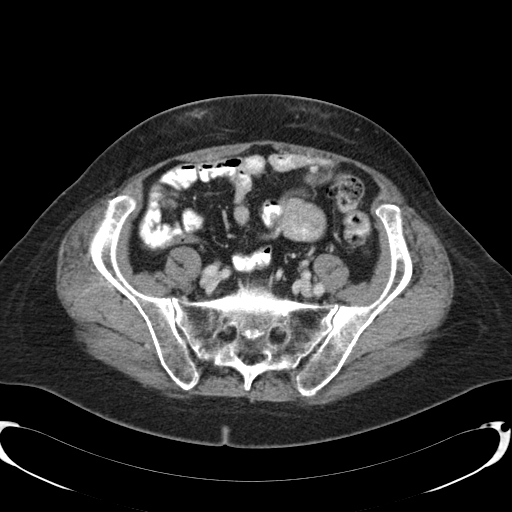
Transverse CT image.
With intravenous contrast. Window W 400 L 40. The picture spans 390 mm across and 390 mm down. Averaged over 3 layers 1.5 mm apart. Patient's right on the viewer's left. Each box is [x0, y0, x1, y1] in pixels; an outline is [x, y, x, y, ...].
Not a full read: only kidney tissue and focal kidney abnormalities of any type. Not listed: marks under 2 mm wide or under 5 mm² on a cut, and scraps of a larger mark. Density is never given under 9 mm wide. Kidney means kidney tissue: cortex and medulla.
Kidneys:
No kidney is on this slice, which lies about 7 cm below the level of the kidney.